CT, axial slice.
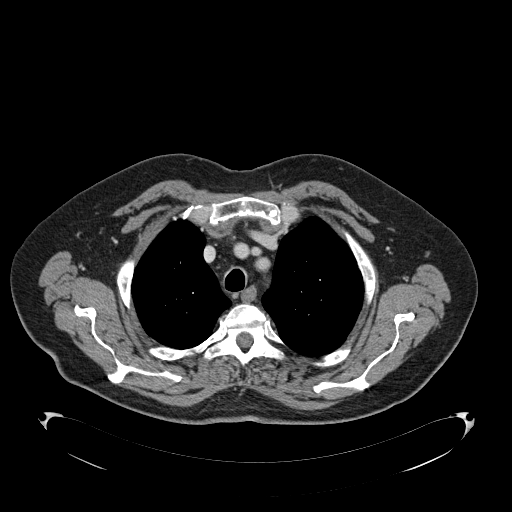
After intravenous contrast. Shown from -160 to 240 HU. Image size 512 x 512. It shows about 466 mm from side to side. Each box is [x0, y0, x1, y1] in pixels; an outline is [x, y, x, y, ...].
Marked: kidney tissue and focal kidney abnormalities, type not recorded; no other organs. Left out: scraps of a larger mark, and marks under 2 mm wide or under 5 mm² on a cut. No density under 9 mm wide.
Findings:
This slice is about 26 cm above the level of the kidneys and shows no kidney.